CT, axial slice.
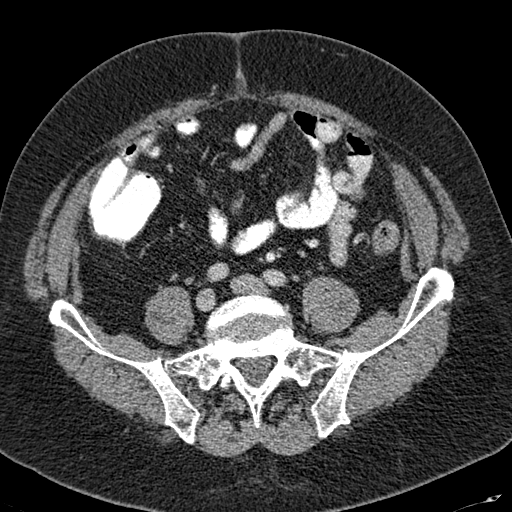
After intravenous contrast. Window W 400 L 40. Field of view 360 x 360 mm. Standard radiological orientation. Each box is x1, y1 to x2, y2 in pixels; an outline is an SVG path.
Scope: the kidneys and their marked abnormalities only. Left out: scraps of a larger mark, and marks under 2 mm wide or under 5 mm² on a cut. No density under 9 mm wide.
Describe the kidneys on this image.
No kidney is on this slice, which lies roughly 6 cm below the level of the kidneys.